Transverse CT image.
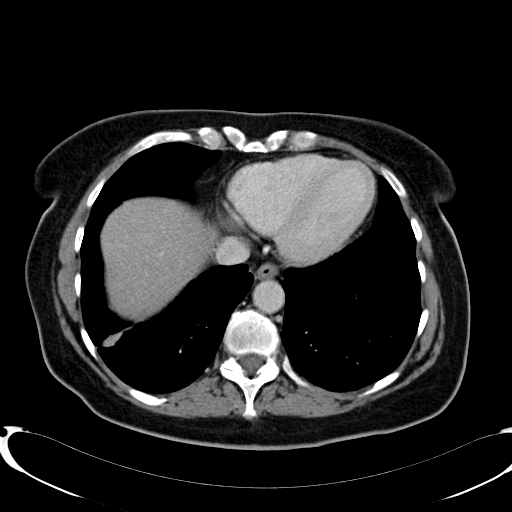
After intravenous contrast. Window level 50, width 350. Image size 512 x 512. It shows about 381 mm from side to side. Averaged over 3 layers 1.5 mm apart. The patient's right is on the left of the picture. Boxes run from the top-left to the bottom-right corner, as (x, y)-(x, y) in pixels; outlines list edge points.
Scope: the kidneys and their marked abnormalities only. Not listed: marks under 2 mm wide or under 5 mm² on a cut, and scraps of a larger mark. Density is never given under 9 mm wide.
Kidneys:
The slice lies above the level of the kidneys, by about 5 cm; no kidney tissue is cut.